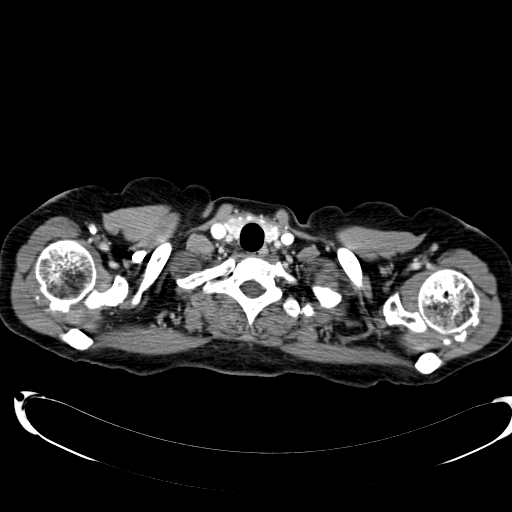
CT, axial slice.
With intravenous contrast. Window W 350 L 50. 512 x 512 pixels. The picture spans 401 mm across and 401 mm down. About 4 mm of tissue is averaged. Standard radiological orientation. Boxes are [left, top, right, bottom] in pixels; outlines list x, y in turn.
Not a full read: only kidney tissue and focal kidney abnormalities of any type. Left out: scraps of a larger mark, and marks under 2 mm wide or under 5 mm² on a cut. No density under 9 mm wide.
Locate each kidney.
This slice is about 28 cm above the level of the kidneys and shows no kidney.
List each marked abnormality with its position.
None.